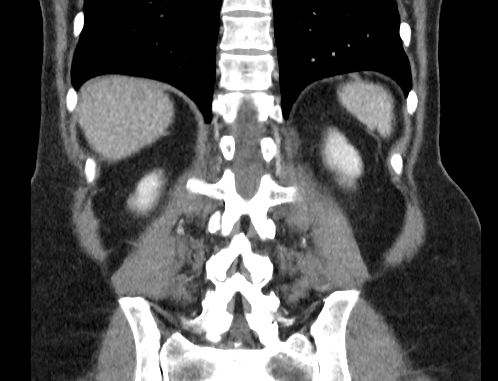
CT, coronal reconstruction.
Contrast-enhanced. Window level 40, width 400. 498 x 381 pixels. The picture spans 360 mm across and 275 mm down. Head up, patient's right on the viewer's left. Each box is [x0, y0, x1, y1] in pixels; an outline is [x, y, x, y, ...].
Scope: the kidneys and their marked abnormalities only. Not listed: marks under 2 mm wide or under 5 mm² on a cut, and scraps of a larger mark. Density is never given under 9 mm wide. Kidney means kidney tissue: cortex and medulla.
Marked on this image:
The right renal parenchyma is at [128, 173, 162, 211]. Left kidney tissue: [324, 131, 362, 185].
No focal abnormality is marked in either kidney on this image.